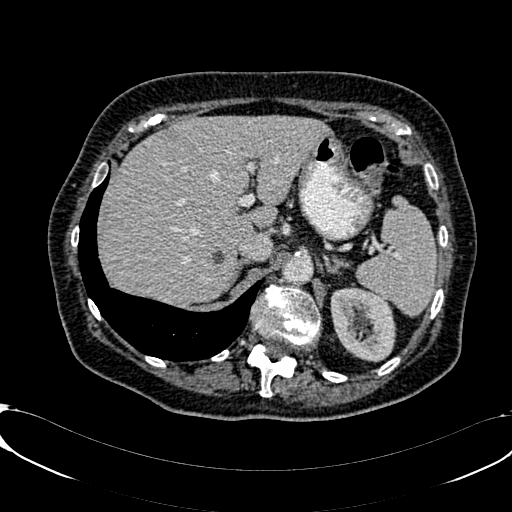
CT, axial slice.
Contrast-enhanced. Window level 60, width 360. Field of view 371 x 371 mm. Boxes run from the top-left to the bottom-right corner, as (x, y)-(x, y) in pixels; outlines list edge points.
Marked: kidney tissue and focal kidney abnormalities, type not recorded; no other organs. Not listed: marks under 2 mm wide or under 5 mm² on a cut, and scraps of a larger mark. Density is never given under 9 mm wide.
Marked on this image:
No right kidney on this image. Left kidney tissue: outline (346, 288) (357, 288) (371, 292) (382, 298) (388, 304) (391, 310) (395, 324) (394, 348) (387, 357) (379, 362) (371, 362) (368, 360) (363, 360) (360, 357) (358, 357) (344, 347) (337, 336) (331, 316) (330, 301) (334, 292), at the level of its upper pole.
No focal abnormality is marked in the left kidney on this image.